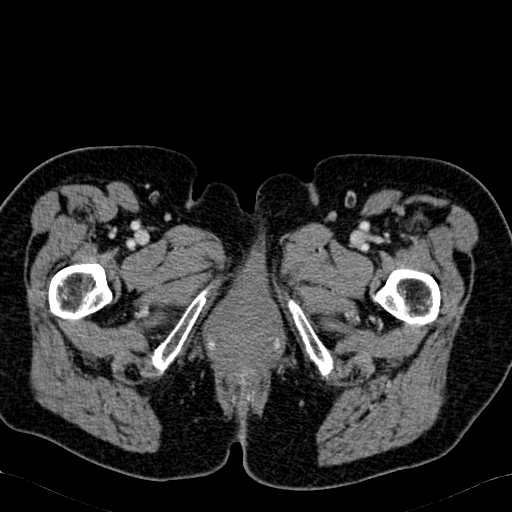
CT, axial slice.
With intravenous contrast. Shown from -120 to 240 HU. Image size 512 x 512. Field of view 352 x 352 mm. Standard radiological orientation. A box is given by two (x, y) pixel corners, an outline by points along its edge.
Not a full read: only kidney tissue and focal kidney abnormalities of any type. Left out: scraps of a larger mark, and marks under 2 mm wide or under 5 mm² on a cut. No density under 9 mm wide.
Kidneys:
The slice lies below the level of the kidney, by about 22 cm; no kidney tissue is cut.